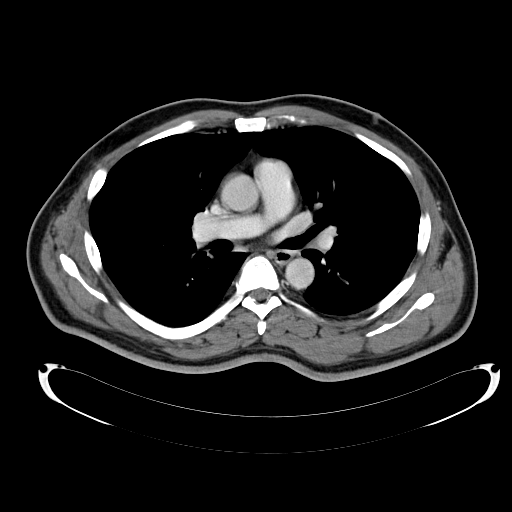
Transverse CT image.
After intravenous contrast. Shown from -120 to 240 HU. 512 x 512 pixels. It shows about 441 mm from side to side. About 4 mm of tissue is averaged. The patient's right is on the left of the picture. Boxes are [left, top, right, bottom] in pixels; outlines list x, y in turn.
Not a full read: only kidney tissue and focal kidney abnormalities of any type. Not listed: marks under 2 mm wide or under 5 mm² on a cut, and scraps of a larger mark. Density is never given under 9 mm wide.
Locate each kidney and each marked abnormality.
This slice is about 13 cm above the level of the kidneys and shows no kidney.